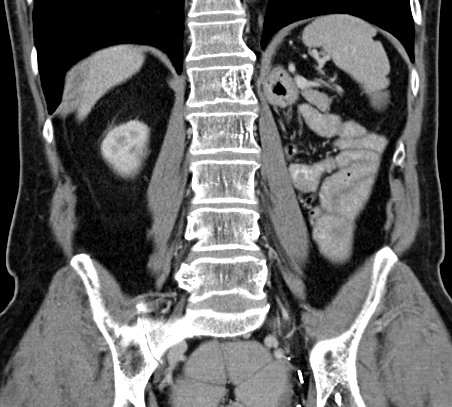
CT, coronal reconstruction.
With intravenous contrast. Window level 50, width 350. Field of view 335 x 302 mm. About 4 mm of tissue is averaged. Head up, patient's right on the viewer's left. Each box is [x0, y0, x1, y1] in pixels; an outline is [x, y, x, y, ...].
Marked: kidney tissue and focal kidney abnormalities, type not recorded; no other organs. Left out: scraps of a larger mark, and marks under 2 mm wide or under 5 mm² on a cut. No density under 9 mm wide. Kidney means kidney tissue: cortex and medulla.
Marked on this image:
The right renal parenchyma is at [100, 118, 150, 177]. The left kidney is not seen on this cut.
No focal abnormality is marked in the right kidney on this image.